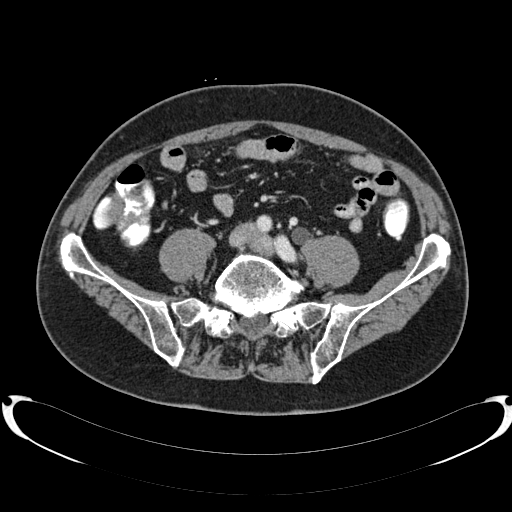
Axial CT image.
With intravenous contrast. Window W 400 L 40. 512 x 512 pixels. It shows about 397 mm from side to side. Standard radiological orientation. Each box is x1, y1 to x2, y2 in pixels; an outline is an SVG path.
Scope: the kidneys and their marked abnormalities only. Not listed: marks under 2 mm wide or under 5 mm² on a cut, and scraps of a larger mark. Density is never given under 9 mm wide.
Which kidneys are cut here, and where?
This slice is roughly 4 cm below the level of the kidneys and shows no kidney.
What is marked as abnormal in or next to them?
None.